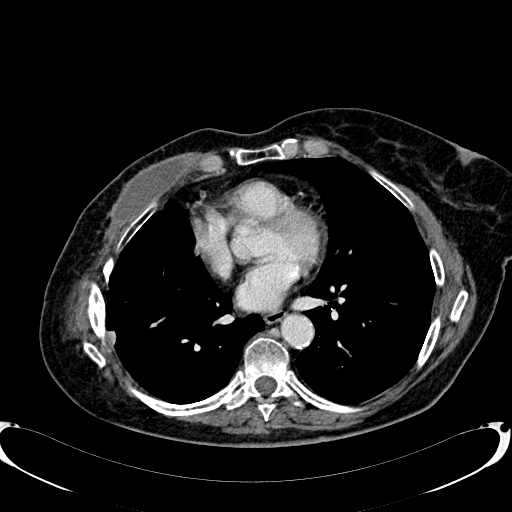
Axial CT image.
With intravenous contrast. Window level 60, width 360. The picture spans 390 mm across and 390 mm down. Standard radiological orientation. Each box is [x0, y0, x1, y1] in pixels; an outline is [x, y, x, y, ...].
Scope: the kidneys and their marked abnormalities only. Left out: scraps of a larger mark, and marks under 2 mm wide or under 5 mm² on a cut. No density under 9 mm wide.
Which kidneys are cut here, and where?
The slice lies above the level of the kidney, by about 12 cm; no kidney tissue is cut.
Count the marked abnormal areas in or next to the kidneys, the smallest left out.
None.